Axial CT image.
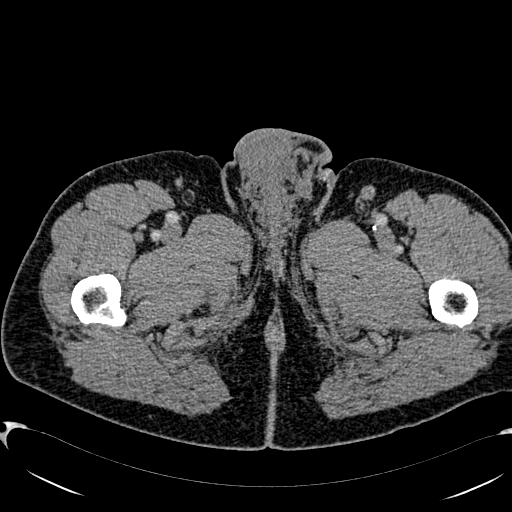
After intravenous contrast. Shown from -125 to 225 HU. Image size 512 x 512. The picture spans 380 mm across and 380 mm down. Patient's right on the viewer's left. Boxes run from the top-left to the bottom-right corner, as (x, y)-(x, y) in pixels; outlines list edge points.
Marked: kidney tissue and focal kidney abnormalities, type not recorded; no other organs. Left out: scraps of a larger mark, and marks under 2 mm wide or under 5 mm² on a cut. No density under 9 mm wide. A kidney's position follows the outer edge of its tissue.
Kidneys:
This slice is roughly 26 cm below the level of the kidney and shows no kidney.